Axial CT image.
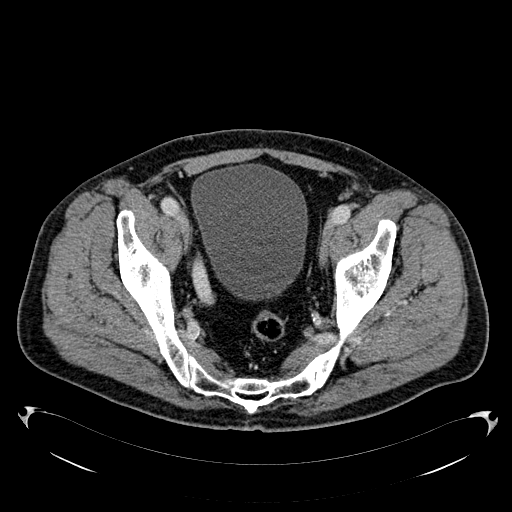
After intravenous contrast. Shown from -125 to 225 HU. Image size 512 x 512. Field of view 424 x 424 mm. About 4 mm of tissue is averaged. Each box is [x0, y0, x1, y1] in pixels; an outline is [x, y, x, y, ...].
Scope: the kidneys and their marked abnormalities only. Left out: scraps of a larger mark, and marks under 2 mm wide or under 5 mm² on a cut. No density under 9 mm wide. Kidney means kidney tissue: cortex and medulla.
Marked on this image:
No kidney is on this slice, which lies roughly 13 cm below the level of the kidney.